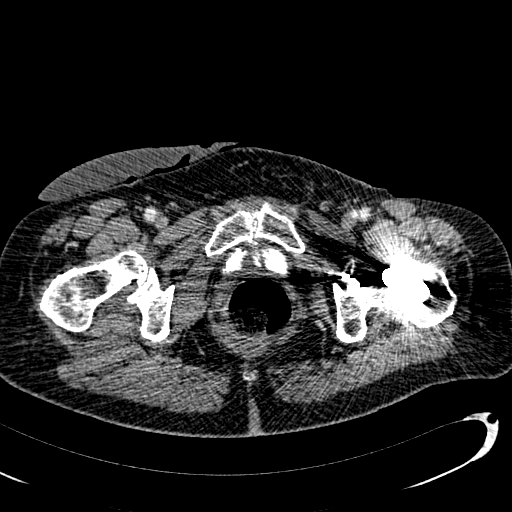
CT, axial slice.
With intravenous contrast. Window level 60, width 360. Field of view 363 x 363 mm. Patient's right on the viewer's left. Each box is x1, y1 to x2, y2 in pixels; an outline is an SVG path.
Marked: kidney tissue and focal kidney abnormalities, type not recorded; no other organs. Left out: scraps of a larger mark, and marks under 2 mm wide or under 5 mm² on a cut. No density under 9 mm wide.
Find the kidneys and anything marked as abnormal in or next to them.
No kidney is on this slice, which lies roughly 15 cm below the level of the kidneys.